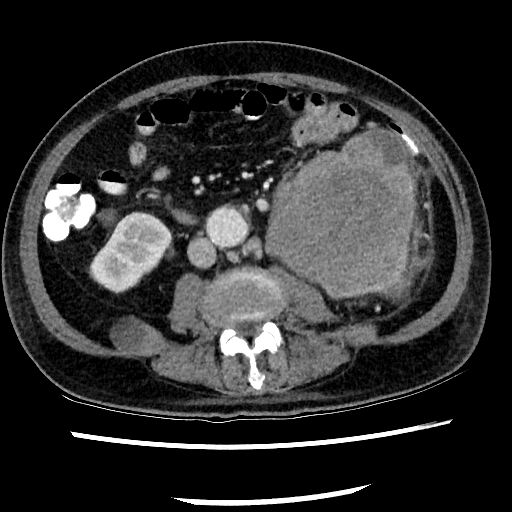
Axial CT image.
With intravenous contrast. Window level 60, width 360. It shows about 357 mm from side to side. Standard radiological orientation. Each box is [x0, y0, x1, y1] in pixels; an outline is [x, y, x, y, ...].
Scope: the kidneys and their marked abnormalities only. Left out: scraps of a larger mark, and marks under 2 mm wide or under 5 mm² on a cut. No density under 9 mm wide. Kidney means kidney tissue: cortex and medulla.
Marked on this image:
Right kidney tissue: outline [136, 213, 147, 214, 151, 217, 158, 219, 168, 229, 171, 234, 171, 244, 163, 254, 158, 264, 151, 271, 145, 274, 136, 285, 126, 291, 111, 291, 104, 285, 99, 283, 94, 277, 92, 274, 92, 264, 99, 252, 107, 244, 118, 224, 124, 218], cut through its lower pole. On the left, this cut meets only the focal lesion; it joins the kidney tissue on other slices.
- The right kidney has a focal lesion of 13 by 11 mm, anterolateral part, at [97, 208, 117, 228]; about 20 HU inside, close to water in density.
- 123 by 111 mm focal lesion of the left kidney, outline [373, 128, 381, 128, 394, 132, 395, 134, 391, 134, 398, 135, 402, 138, 410, 148, 415, 158, 417, 170, 416, 223, 419, 229, 419, 266, 413, 279, 409, 282, 407, 289, 401, 295, 391, 296, 386, 293, 378, 293, 358, 297, 333, 298, 331, 297, 331, 295, 324, 292, 314, 283, 297, 275, 278, 256, 271, 253, 268, 250, 265, 242, 265, 236, 270, 222, 272, 205, 279, 185, 291, 173, 324, 152, 332, 150, 341, 151, 355, 137]; average density 60 HU.